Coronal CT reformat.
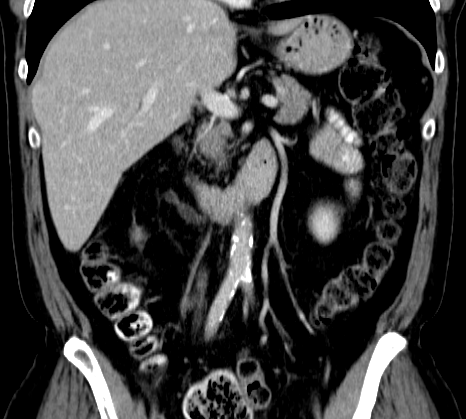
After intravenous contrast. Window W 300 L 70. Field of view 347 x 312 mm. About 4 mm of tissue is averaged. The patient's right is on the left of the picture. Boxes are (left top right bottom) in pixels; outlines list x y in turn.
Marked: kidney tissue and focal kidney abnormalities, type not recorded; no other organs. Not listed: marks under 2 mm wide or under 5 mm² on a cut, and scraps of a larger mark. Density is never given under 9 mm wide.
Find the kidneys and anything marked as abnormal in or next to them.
No right kidney on this image. Left kidney tissue: outline (319 206 326 206 333 210 335 218 337 220 337 229 335 234 328 242 320 242 314 236 311 229 311 216 313 214 314 210).
No focal abnormality is marked in the left kidney on this image.